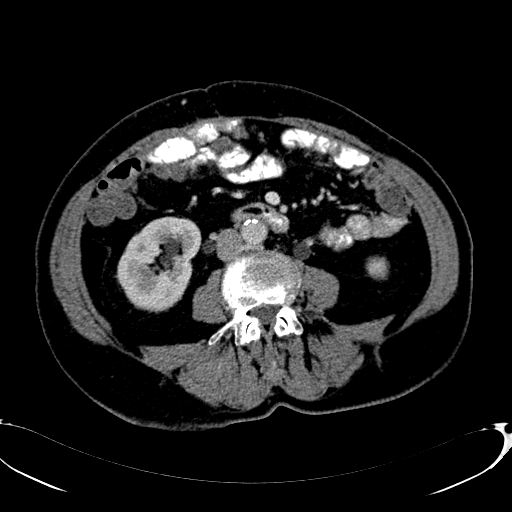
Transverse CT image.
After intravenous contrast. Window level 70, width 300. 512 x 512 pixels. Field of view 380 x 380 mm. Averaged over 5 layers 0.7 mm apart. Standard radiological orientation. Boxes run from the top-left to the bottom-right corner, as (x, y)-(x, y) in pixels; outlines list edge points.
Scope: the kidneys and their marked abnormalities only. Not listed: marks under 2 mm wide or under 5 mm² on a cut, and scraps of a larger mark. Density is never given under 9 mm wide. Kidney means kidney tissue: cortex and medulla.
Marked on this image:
Right kidney (116, 215)-(204, 312). The left renal parenchyma is at (366, 256)-(390, 279), at the level of its lower third.
No focal abnormality is recorded in either kidney on this cut.